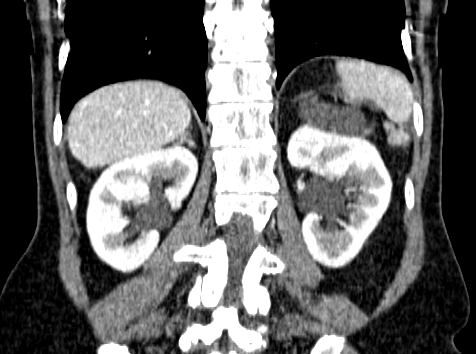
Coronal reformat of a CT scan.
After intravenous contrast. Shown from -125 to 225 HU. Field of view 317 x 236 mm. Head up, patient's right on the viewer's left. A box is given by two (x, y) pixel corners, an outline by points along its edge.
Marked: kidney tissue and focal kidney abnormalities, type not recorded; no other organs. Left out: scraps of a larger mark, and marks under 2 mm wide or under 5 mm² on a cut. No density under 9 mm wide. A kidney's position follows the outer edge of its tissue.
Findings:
Right kidney (84, 144)-(201, 275). Left kidney tissue: (286, 124)-(394, 270).
No abnormality is recorded in either kidney on this cut.